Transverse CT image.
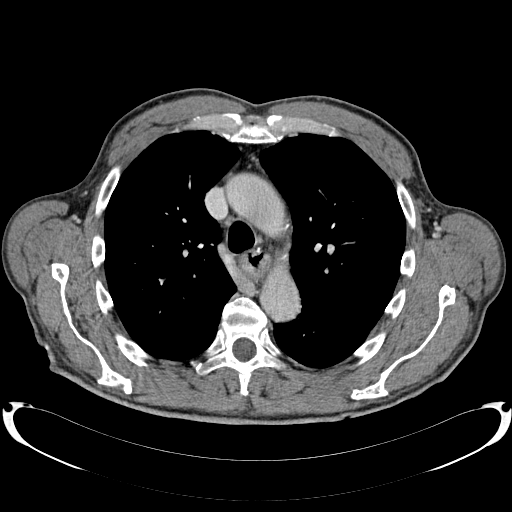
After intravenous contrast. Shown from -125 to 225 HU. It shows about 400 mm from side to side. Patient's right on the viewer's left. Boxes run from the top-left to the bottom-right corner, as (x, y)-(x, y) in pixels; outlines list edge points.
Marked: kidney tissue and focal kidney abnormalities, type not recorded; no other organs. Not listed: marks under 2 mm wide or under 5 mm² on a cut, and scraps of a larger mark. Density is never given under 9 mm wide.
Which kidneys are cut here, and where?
This slice is roughly 13 cm above the level of the kidneys and shows no kidney.
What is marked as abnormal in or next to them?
None.